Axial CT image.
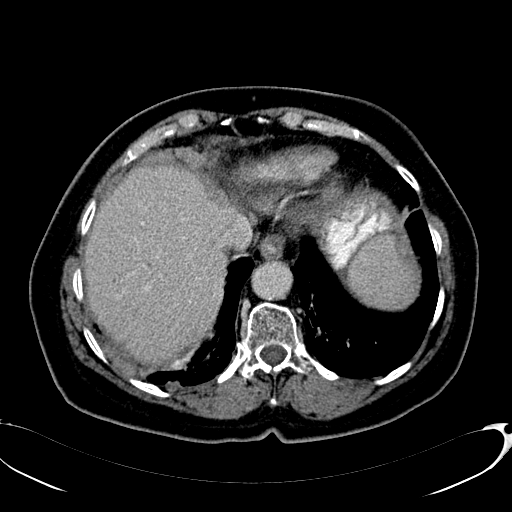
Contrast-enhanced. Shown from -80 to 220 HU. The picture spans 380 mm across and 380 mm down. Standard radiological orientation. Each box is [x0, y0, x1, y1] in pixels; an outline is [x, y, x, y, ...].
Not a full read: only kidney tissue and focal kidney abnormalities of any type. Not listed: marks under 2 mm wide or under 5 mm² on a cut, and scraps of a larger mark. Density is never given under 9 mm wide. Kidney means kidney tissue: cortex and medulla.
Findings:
This slice is about 5 cm above the level of the kidneys and shows no kidney.